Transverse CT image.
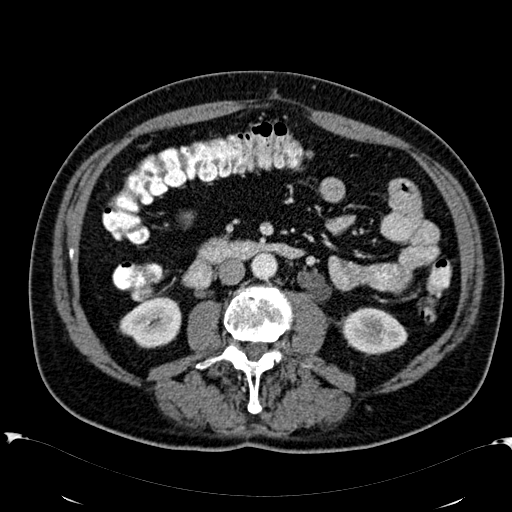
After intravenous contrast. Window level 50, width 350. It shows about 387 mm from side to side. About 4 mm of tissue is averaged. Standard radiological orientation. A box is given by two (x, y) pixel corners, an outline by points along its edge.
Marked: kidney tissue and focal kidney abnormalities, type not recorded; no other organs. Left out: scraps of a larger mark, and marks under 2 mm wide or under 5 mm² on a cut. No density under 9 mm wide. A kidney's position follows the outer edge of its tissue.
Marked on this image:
Right kidney (118, 296)-(183, 350); the slice crosses its lower third. Left kidney (341, 306)-(409, 356), at the level of its lower third.
No lesion is recorded in either kidney on this cut.